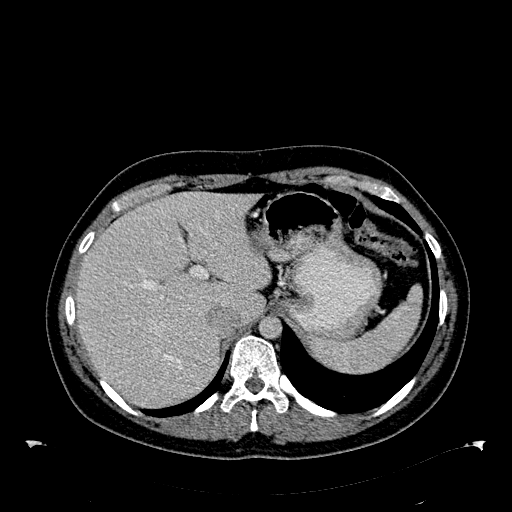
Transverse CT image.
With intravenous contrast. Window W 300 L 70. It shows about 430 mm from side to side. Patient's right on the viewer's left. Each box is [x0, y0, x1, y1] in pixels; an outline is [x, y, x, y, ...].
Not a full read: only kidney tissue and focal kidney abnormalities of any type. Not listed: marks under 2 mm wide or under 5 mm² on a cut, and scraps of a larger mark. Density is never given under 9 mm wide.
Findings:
The slice lies above the level of the kidneys, by less than 3 cm; no kidney tissue is cut.